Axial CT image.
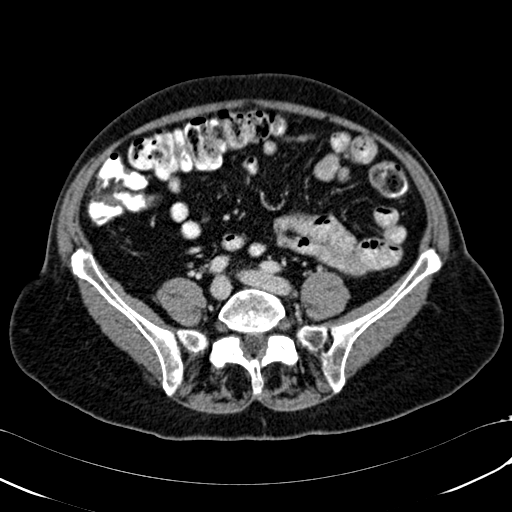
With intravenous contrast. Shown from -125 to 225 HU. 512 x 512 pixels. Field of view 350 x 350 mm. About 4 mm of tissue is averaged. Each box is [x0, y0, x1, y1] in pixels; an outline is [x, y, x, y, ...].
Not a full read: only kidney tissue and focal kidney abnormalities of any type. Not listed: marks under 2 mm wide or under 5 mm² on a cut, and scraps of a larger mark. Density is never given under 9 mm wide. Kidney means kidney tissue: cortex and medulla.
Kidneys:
No kidney is on this slice, which lies roughly 4 cm below the level of the kidneys.